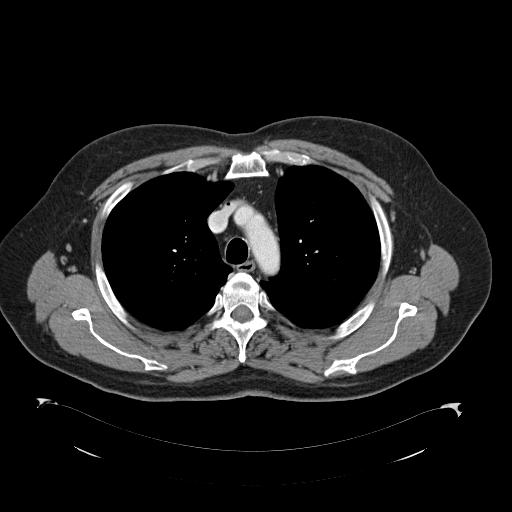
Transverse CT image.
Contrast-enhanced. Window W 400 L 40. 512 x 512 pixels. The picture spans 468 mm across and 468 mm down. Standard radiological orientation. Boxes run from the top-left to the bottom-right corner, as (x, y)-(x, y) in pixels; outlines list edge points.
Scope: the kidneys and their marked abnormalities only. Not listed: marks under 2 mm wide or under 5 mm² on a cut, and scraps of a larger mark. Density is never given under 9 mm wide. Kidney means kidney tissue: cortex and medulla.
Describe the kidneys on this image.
No kidney is on this slice, which lies about 20 cm above the level of the kidneys.